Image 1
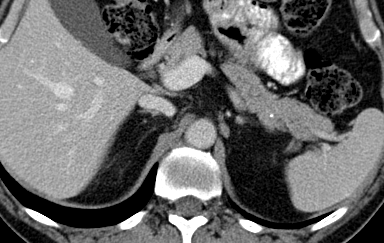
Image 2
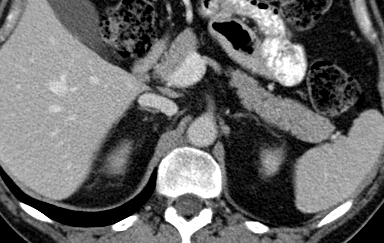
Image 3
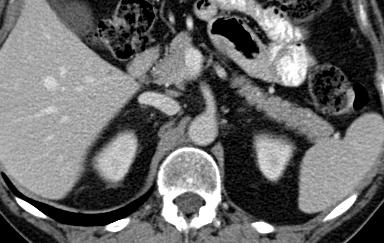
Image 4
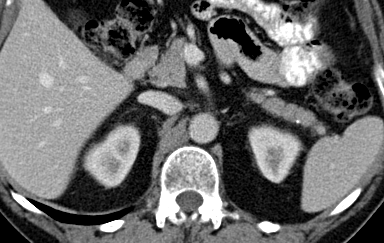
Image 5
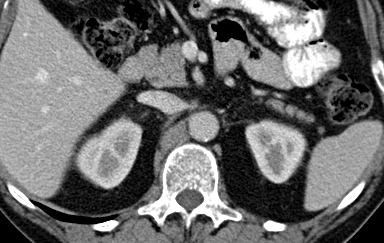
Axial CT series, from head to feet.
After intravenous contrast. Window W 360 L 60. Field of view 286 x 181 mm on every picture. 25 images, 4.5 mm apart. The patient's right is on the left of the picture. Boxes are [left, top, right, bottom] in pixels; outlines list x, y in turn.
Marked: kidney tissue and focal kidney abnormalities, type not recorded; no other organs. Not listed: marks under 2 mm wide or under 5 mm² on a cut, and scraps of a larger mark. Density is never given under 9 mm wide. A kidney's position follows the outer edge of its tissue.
The left kidney comes into view on image 2. The right kidney comes into view on image 2. Image 5: right kidney [76, 118, 144, 191] and left kidney [244, 119, 307, 186]. No lesion is marked on images 1 to 5.
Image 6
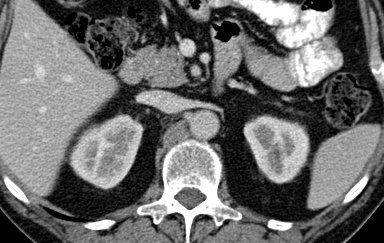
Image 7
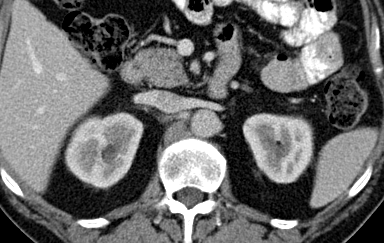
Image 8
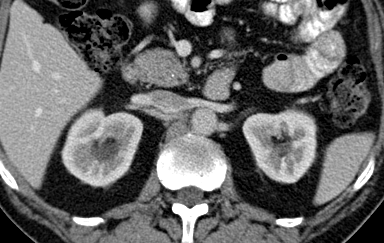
Image 7: right kidney [64, 111, 146, 189] and left kidney [241, 111, 315, 186]. No lesion is marked on images 6 to 8.
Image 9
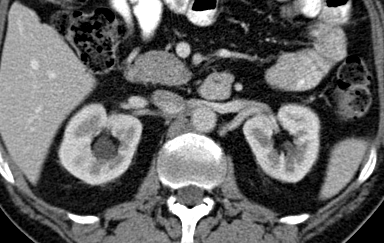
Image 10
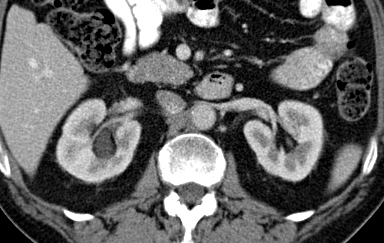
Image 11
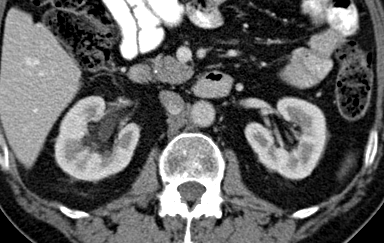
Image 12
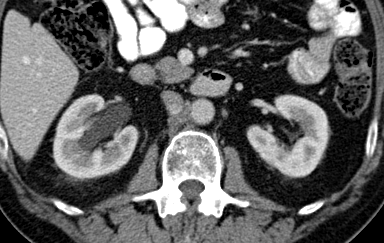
On image 9, right kidney [57, 102, 145, 186] and left kidney [241, 102, 322, 184]. No lesion is marked on images 9 to 12.
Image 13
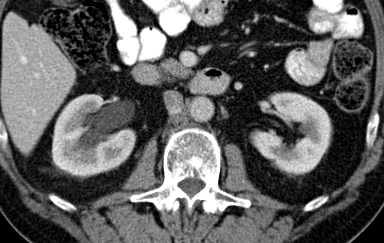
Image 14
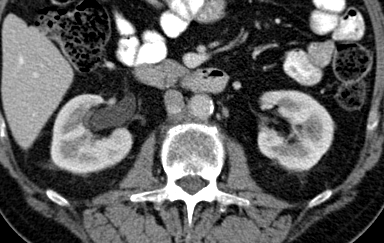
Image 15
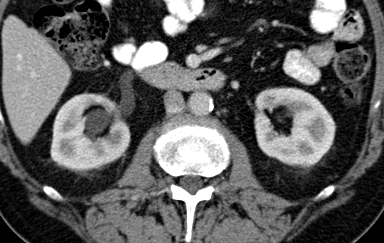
On image 14, right kidney [48, 92, 134, 176] and left kidney [255, 88, 335, 173]. Images 13 to 15: no lesion recorded.
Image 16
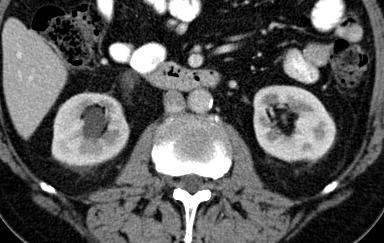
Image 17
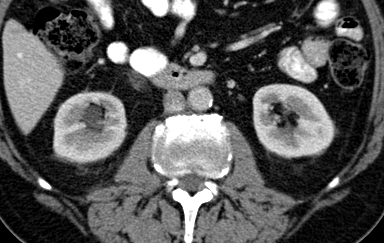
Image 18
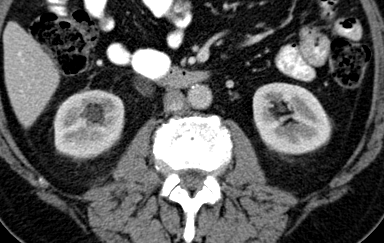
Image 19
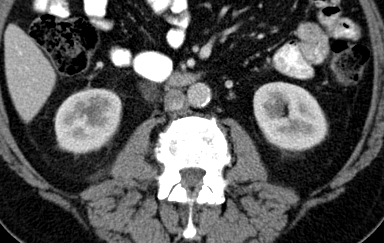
On image 17, right kidney [52, 90, 127, 165] and left kidney [251, 82, 337, 160]. Images 16 to 19: no lesion recorded.
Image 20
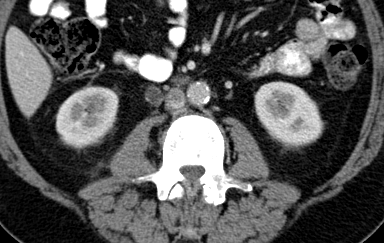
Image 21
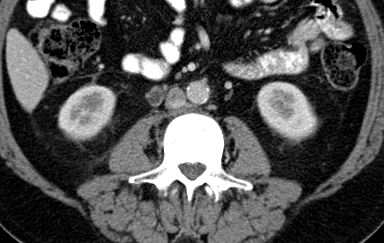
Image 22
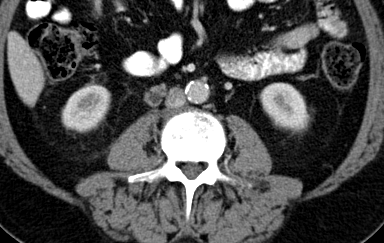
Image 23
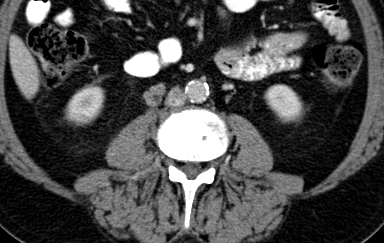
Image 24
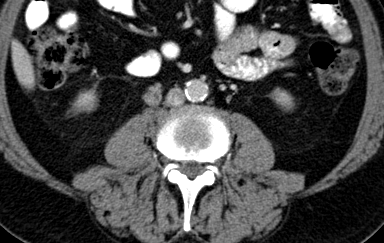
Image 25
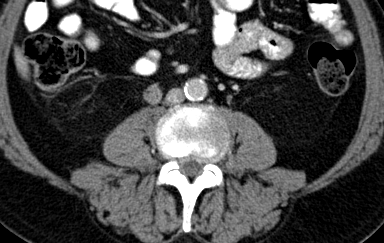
On image 24, right kidney [71, 87, 100, 115] and left kidney [270, 87, 295, 108]. Images 20 to 25: no lesion recorded. Left kidney: last seen on image 24. Right kidney: last seen on image 24.
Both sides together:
Right kidney: about 12 cm long, about 170 mL of kidney tissue, no marked lesions.
The left kidney measures about 12 cm from pole to pole (tissue volume about 170 mL), with no marked lesions.